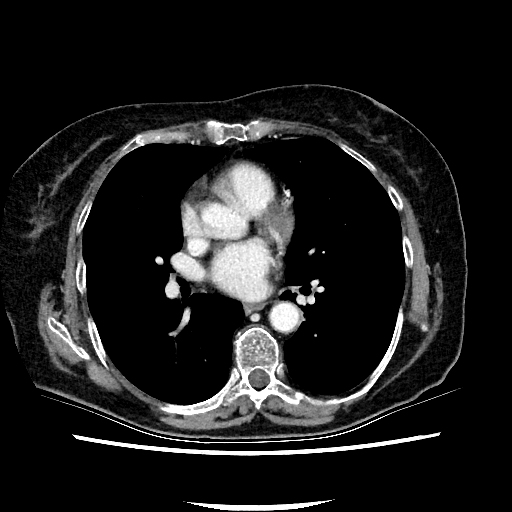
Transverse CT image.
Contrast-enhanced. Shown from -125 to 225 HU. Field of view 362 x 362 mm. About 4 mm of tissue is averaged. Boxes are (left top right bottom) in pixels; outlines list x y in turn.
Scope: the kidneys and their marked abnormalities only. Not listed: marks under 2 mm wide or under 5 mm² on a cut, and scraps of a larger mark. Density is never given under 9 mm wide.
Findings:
The slice lies above the level of the kidneys, by roughly 13 cm; no kidney tissue is cut.